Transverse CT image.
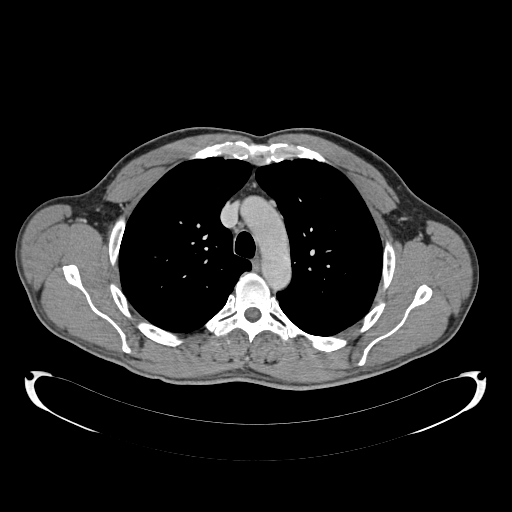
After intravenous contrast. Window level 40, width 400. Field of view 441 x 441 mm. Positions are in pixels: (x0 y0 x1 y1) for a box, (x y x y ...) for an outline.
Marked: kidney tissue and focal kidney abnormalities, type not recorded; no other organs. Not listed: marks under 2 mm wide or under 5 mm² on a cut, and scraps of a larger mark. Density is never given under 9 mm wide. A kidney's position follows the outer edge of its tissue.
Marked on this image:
The slice lies above the level of the kidneys, by roughly 21 cm; no kidney tissue is cut.